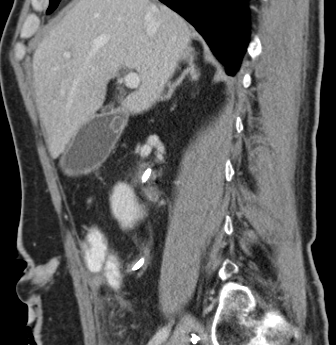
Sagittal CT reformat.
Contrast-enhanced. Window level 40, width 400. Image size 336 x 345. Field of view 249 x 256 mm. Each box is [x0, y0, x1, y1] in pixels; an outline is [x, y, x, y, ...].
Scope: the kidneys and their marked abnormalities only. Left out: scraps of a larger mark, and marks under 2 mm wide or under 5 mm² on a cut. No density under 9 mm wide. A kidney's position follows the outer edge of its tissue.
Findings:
Right kidney tissue: outline [119, 183, 126, 183, 132, 189, 140, 203, 141, 209, 143, 212, 143, 216, 138, 222, 129, 228, 125, 228, 121, 225, 112, 211, 111, 200, 112, 194].
The right kidney shows no marked lesion here.